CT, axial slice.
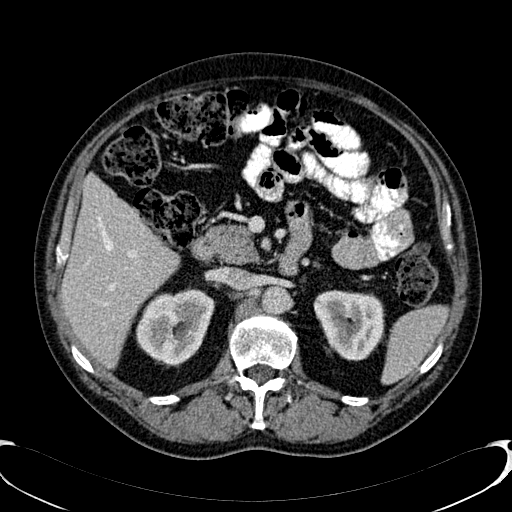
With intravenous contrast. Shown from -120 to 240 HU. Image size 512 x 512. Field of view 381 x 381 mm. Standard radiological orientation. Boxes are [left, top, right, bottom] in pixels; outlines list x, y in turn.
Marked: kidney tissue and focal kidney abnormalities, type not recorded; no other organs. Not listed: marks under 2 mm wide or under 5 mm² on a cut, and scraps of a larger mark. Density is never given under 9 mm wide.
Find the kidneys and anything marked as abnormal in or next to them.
Right kidney tissue: outline [187, 290, 199, 290, 200, 292, 206, 294, 214, 301, 215, 306, 212, 313, 210, 325, 207, 329, 206, 337, 204, 338, 203, 343, 198, 351, 184, 363, 168, 364, 156, 360, 154, 357, 145, 352, 138, 344, 137, 327, 138, 323, 140, 322, 142, 313, 144, 312, 149, 302, 154, 300, 160, 294, 178, 294, 186, 292], cut through its upper pole. Left kidney tissue: outline [331, 290, 337, 290, 338, 292, 346, 293, 372, 294, 373, 296, 379, 298, 379, 300, 382, 302, 384, 320, 382, 339, 376, 345, 374, 351, 364, 359, 357, 361, 345, 359, 344, 357, 340, 356, 328, 343, 327, 336, 325, 335, 323, 326, 321, 325, 315, 313, 314, 301, 320, 294, 330, 292], cut through its upper pole.
No focal lesion is recorded in either kidney on this cut.